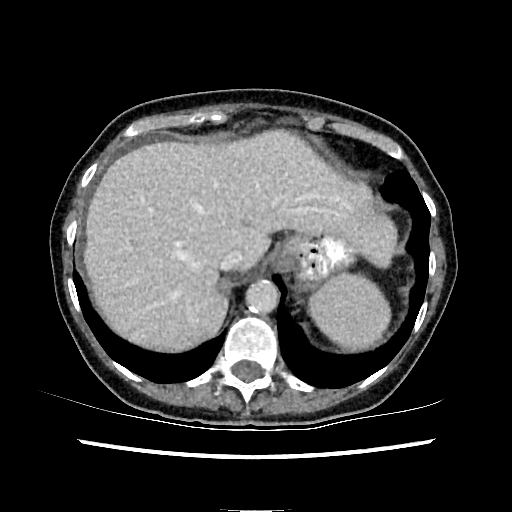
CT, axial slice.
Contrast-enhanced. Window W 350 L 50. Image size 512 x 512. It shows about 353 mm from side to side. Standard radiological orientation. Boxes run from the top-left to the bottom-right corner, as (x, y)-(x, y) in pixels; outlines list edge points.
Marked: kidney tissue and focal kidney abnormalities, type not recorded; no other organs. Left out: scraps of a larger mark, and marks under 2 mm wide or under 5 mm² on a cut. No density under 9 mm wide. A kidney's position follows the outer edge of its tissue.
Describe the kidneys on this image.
The slice lies above the level of the kidneys, by about 3 cm; no kidney tissue is cut.